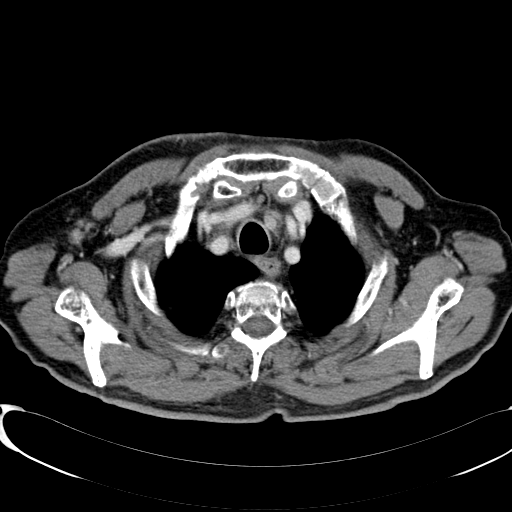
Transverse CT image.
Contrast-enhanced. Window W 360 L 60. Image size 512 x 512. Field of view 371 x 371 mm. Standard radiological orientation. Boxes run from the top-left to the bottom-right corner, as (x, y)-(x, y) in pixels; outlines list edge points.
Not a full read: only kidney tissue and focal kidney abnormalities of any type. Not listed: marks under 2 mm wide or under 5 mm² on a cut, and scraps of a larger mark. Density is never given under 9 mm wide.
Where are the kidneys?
The slice lies above the level of the kidneys, by about 22 cm; no kidney tissue is cut.
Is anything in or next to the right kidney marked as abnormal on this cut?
No.
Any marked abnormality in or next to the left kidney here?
No.